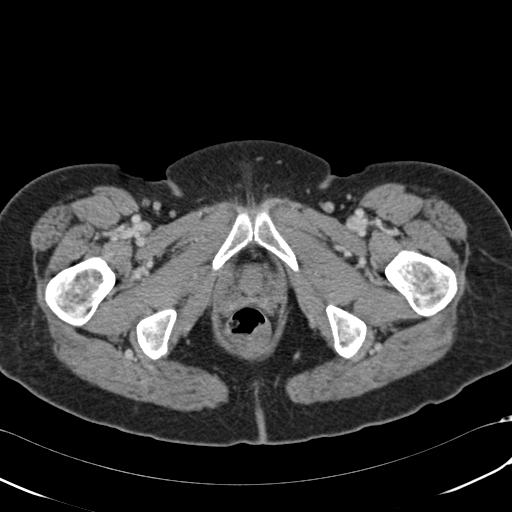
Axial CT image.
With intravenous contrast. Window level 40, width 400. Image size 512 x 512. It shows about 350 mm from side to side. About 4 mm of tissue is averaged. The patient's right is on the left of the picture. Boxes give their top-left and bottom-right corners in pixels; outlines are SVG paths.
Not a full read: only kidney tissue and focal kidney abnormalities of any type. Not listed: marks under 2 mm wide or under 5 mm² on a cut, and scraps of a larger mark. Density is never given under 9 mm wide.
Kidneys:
This slice is about 19 cm below the level of the kidneys and shows no kidney.